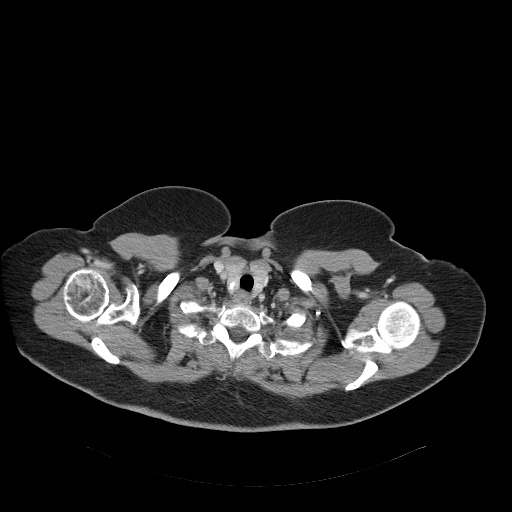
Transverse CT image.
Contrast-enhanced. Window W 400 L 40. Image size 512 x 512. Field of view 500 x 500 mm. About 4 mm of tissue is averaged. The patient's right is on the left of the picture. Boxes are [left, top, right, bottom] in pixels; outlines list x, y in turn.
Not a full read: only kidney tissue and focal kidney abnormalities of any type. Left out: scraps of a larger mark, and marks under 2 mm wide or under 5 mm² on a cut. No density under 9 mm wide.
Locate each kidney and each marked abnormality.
The slice lies above the level of the kidneys, by roughly 25 cm; no kidney tissue is cut.